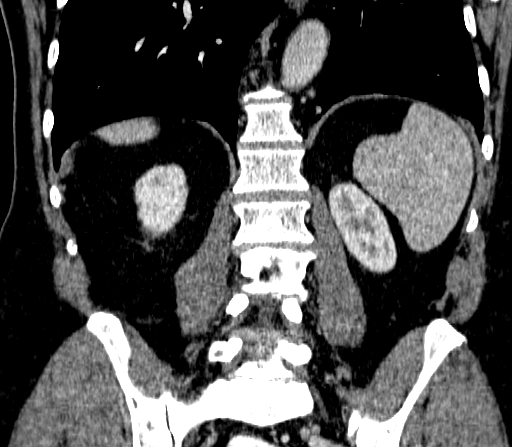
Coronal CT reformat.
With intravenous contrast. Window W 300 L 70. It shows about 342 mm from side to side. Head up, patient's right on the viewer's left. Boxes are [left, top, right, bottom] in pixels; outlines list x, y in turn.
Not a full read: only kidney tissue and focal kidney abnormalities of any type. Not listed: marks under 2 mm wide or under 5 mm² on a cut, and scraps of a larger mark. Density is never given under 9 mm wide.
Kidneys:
Right kidney tissue: outline [154, 166, 179, 166, 181, 168, 186, 178, 187, 202, 181, 219, 171, 233, 167, 234, 162, 238, 156, 238, 151, 240, 142, 231, 141, 226, 139, 224, 138, 208, 135, 202, 135, 184, 147, 171, 149, 171]. Left kidney tissue: outline [336, 184, 355, 184, 360, 189, 362, 189, 379, 207, 384, 216, 394, 240, 395, 251, 397, 256, 394, 267, 384, 274, 377, 274, 368, 269, 365, 269, 345, 245, 334, 220, 333, 214, 329, 208, 331, 189].
No lesion is recorded in either kidney on this cut.